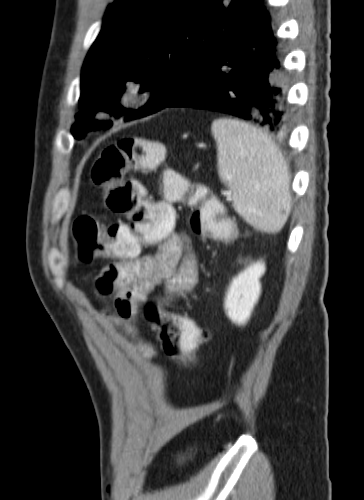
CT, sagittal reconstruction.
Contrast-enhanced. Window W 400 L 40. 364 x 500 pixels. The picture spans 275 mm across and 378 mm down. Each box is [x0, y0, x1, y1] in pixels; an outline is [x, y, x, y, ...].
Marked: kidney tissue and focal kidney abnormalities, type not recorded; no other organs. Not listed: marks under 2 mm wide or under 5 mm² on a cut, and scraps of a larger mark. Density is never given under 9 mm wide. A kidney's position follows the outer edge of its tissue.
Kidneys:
Left kidney [222, 258, 267, 328].